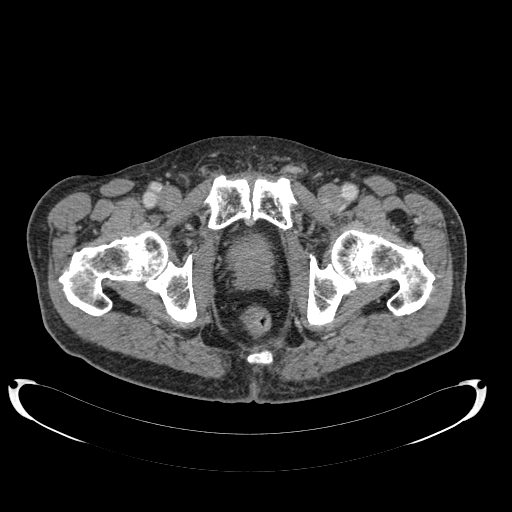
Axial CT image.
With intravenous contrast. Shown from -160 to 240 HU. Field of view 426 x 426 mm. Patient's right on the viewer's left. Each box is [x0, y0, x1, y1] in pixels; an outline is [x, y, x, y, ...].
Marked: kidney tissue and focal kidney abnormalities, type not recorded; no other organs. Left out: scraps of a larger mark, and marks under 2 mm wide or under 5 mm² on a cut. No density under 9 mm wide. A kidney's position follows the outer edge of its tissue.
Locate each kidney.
The slice lies below the level of the kidneys, by about 18 cm; no kidney tissue is cut.
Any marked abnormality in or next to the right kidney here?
No.
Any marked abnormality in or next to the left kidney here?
No.